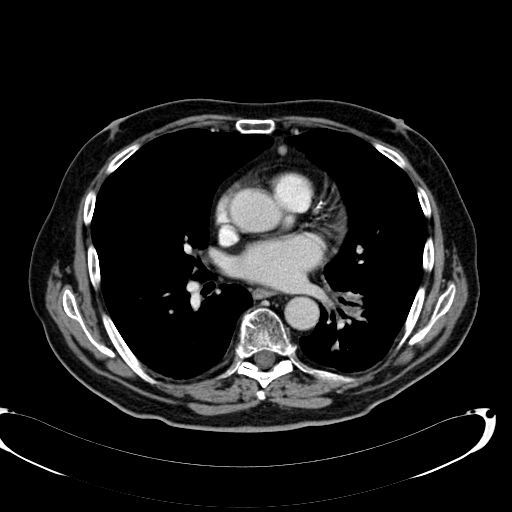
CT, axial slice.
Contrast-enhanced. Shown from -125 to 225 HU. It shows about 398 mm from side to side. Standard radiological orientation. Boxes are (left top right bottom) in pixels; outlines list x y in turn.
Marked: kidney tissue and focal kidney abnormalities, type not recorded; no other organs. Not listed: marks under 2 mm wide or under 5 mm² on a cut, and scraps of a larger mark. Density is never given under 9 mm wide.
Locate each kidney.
The slice lies above the level of the kidneys, by roughly 12 cm; no kidney tissue is cut.
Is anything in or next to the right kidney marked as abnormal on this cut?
No.
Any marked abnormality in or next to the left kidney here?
No.